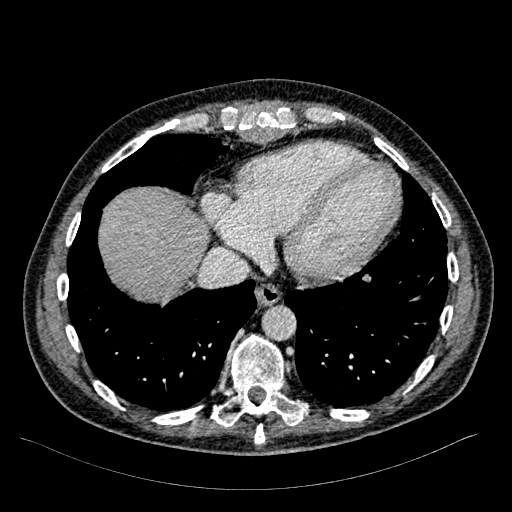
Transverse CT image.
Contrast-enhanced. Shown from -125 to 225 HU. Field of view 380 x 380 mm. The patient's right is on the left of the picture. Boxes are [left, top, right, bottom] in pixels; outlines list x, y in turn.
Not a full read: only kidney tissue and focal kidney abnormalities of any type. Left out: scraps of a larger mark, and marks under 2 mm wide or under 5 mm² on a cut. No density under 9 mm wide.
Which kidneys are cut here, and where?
The slice lies above the level of the kidneys, by about 6 cm; no kidney tissue is cut.
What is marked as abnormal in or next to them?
None.